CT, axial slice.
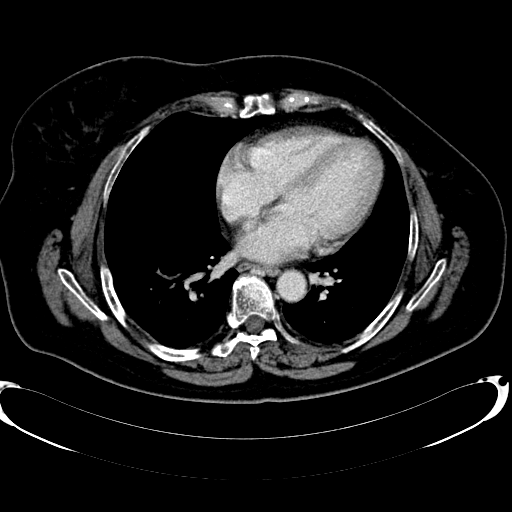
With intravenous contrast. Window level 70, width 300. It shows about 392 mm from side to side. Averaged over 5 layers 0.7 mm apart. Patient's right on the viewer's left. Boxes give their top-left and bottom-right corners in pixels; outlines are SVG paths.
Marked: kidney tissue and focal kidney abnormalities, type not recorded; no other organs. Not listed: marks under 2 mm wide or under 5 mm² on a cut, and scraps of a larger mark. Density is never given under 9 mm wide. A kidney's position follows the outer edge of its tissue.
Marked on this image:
The slice lies above the level of the kidneys, by about 10 cm; no kidney tissue is cut.